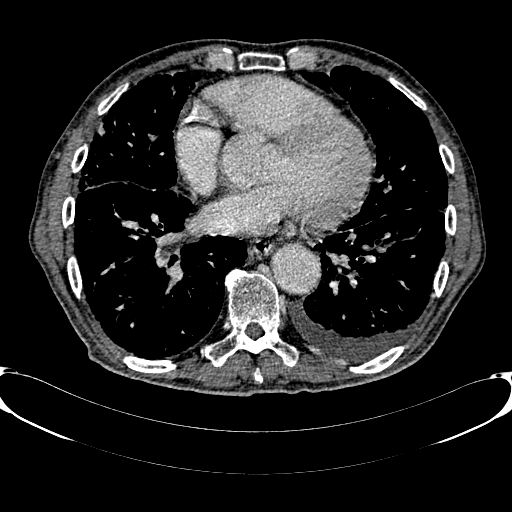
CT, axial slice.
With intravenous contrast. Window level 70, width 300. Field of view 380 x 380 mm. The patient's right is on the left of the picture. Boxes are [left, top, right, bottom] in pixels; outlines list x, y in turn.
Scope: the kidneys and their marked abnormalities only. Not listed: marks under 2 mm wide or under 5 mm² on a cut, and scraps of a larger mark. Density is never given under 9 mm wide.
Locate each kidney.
This slice is roughly 9 cm above the level of the kidneys and shows no kidney.
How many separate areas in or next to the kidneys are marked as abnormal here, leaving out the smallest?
None.